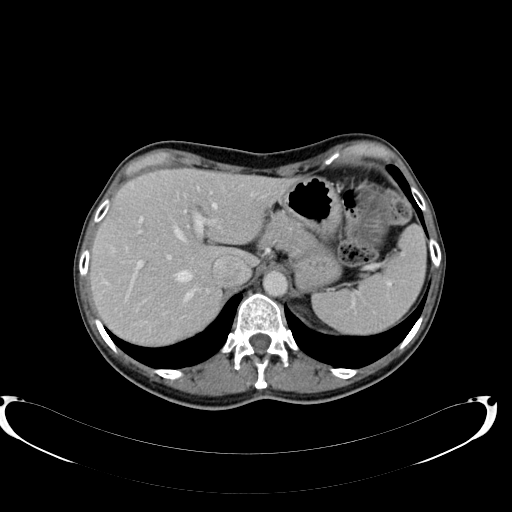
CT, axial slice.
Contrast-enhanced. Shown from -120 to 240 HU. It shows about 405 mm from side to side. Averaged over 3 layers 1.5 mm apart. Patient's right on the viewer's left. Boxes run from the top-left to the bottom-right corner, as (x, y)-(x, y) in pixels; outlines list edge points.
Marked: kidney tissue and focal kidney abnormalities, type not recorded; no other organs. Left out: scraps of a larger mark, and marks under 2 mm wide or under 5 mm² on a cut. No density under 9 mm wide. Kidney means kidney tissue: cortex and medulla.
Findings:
This slice is less than 3 cm above the level of the kidney and shows no kidney.